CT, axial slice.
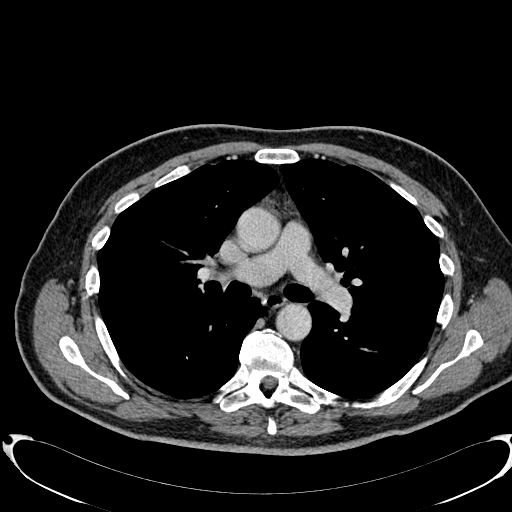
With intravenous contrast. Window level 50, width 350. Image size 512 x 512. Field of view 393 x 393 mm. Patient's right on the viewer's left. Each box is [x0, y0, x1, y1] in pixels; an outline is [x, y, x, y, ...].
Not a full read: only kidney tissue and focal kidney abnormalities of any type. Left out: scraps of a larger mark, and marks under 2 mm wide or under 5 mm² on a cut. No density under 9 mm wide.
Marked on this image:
The slice lies above the level of the kidneys, by roughly 18 cm; no kidney tissue is cut.